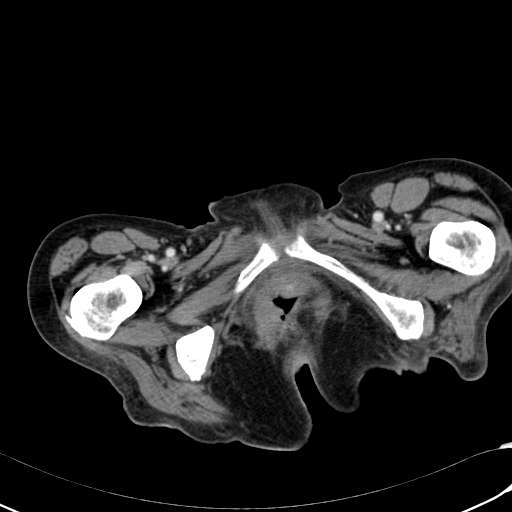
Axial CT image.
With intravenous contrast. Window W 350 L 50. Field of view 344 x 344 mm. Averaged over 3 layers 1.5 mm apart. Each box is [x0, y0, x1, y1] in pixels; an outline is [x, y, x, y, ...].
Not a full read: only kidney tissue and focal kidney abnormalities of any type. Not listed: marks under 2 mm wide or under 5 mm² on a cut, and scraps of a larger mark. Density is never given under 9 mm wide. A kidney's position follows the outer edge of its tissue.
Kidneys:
This slice is about 21 cm below the level of the kidneys and shows no kidney.